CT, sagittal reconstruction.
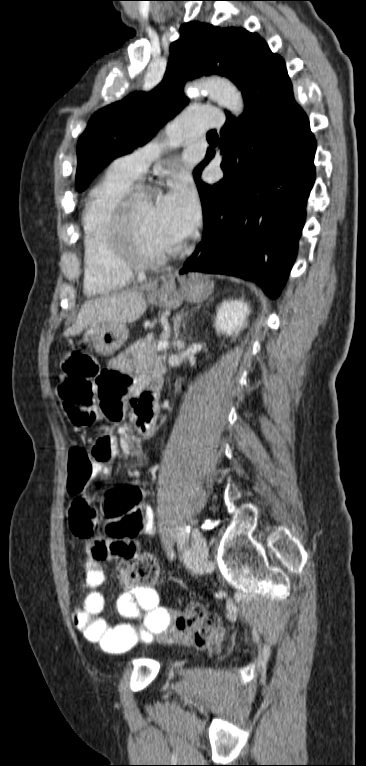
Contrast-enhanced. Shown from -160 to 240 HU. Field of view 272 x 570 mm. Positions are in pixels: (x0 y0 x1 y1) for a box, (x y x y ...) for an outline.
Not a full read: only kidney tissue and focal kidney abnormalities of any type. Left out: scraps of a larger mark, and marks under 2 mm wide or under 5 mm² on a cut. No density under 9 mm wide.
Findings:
Left kidney tissue: (213 298 252 339).
No focal abnormality is marked in the left kidney on this image.